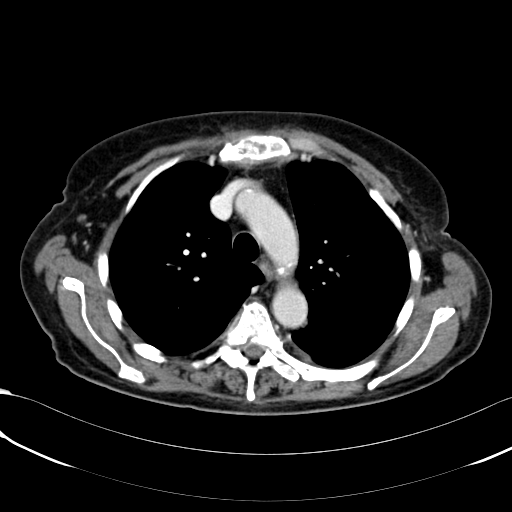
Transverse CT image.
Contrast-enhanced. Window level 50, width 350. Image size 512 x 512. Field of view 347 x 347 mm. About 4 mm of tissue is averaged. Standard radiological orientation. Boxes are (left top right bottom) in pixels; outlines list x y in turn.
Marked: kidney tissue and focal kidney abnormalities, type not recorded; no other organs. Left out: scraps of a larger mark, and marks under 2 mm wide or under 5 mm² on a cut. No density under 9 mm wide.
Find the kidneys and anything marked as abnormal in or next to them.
No kidney is on this slice, which lies about 16 cm above the level of the kidneys.